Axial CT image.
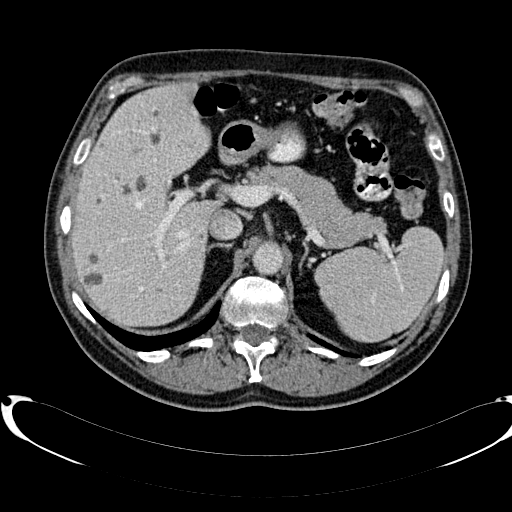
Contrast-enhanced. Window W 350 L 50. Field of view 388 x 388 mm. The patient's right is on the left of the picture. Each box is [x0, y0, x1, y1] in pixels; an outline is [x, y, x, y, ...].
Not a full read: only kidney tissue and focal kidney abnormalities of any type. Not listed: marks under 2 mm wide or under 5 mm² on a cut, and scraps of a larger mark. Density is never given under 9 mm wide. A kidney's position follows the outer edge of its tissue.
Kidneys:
No kidney is on this slice, which lies less than 3 cm above the level of the kidneys.